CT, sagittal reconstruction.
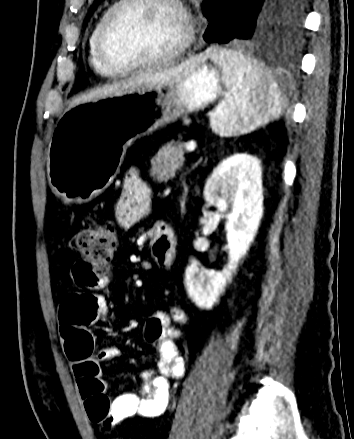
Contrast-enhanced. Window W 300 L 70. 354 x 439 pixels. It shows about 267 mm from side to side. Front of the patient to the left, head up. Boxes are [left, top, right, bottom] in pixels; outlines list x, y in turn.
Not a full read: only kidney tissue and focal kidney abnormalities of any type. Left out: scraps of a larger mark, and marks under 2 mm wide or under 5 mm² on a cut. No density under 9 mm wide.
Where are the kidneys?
The left renal parenchyma is at [182, 151, 265, 311].
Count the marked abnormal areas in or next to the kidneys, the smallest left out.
None.
No focal abnormality is recorded in the left kidney on this cut.